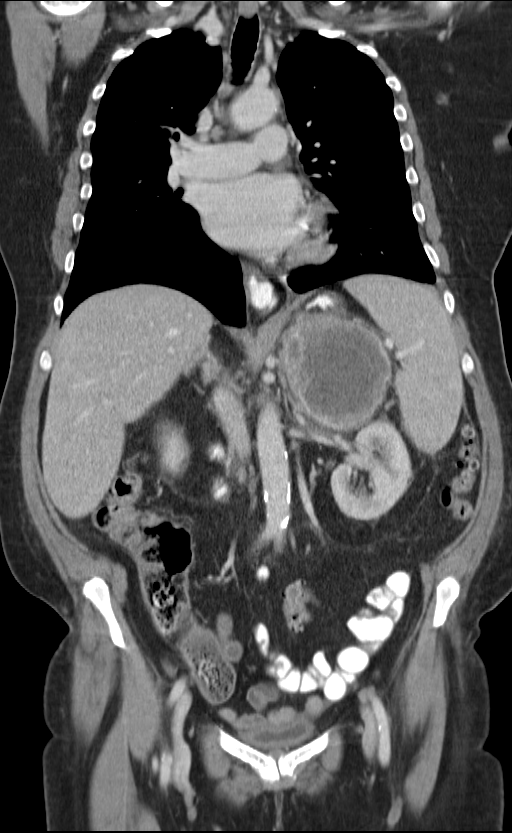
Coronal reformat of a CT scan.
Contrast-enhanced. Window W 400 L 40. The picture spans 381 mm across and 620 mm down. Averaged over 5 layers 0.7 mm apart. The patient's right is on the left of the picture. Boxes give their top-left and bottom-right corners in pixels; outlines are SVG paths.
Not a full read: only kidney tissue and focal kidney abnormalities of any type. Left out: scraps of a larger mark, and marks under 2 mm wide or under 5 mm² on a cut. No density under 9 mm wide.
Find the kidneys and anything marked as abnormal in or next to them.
The right renal parenchyma is at x1=157 y1=421 x2=190 y2=477. Left kidney tissue: outline M372 423L385 424L386 427L393 428L399 434L409 454L412 476L404 494L390 511L384 516H382L378 520H353L341 511L333 496L331 486L332 473L340 464L347 459L349 455L357 456L361 455L359 454L358 450L357 435L364 427H367Z.
| Finding and side | Description | Size on this cut | Attenuation | Position |
|---|---|---|---|---|
| mass next to the left kidney | more likely adrenal than renal | 9.2 x 7.6 cm | attenuation near 35 HU, lower than the kidney tissue beside it (about 120 HU) | outline M314 318L341 319L357 323L366 327L372 331L380 340L388 361L383 394L370 419L364 423L362 427H357L353 431L354 433H347L345 435H333L329 433H323L328 431L323 430L315 419L301 411L297 395L292 391L287 379L288 373L286 369L285 339L293 325L301 321Z |
No focal abnormality is recorded in the right kidney on this cut.